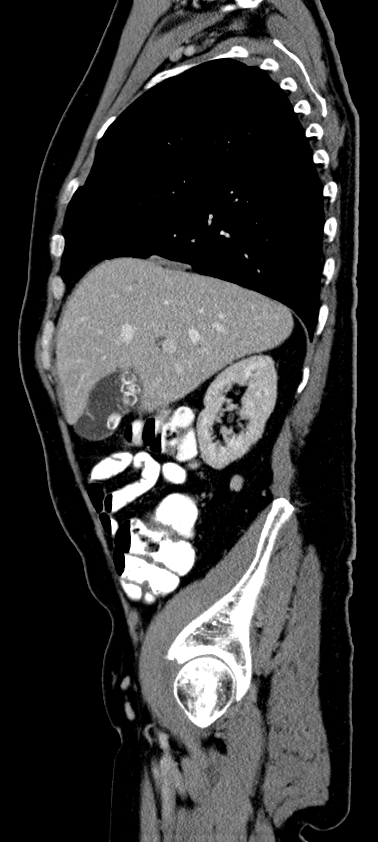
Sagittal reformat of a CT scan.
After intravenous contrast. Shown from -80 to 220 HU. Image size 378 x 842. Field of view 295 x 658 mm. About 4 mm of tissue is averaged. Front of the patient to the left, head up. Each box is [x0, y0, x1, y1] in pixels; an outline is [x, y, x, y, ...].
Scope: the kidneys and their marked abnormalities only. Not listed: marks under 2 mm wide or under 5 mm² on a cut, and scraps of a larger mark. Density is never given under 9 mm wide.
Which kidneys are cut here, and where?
Right kidney tissue: outline [258, 355, 267, 356, 273, 362, 277, 374, 276, 400, 270, 416, 265, 424, 260, 439, 244, 456, 222, 469, 214, 469, 208, 465, 202, 457, 201, 448, 198, 443, 197, 437, 196, 423, 198, 416, 204, 408, 205, 394, 216, 377, 224, 369, 241, 360].
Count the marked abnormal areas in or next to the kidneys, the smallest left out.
None.
The right kidney shows no marked focal lesion here.